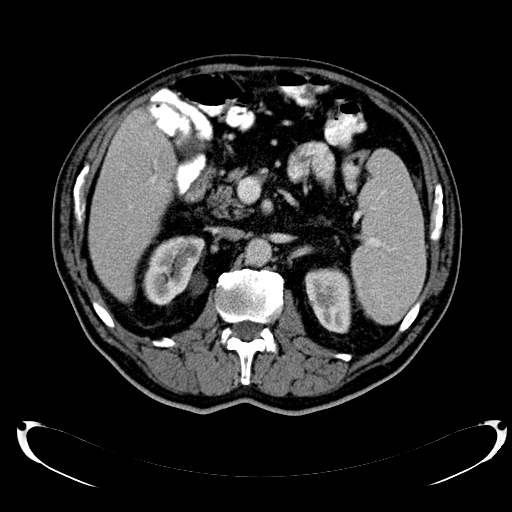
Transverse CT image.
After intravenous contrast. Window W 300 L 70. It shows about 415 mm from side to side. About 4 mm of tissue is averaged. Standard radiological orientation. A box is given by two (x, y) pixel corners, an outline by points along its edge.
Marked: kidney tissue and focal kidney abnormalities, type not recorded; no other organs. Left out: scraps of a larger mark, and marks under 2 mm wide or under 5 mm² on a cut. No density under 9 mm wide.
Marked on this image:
Right kidney tissue: outline (179, 237) (198, 238) (203, 240) (204, 244) (206, 240) (205, 256) (203, 260) (193, 270) (189, 283) (178, 296) (164, 305) (155, 304) (149, 300) (144, 287) (148, 261) (155, 249) (161, 243), cut through its upper pole. Left kidney tissue: outline (323, 269) (341, 271) (347, 276) (349, 281) (350, 326) (348, 331) (343, 334) (328, 331) (326, 328) (322, 326) (318, 321) (315, 312) (313, 311) (313, 303) (308, 299) (305, 283) (306, 275) (310, 271), at the level of its upper pole.
- Abnormality of the right kidney, at (184, 247)-(196, 256); seen only at its margin on this cut.
- 19 x 15 mm abnormality of the right kidney, posteromedial part, at (189, 272)-(208, 296); average density 10 HU, near water density.
- Abnormality of the left kidney, at (308, 300)-(314, 306); smaller than 5 mm in this plane.